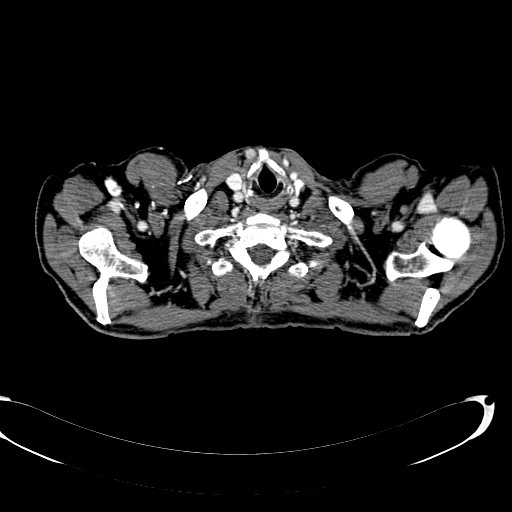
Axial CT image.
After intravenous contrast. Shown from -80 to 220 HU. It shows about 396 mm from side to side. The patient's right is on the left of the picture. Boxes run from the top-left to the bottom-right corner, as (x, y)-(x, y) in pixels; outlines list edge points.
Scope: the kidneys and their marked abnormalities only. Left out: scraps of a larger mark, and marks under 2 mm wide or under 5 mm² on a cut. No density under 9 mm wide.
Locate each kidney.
No kidney is on this slice, which lies about 27 cm above the level of the kidney.
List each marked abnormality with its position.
None.